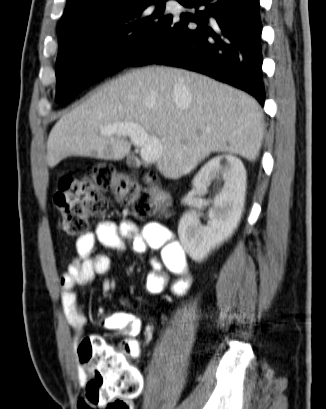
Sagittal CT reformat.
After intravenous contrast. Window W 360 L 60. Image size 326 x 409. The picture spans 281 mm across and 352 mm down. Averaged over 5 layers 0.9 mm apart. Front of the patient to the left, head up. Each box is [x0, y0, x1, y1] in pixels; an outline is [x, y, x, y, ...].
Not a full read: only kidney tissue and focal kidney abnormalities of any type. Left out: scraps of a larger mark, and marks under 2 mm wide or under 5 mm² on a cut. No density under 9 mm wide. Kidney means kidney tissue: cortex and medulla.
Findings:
The right renal parenchyma is at [176, 152, 248, 263].
9 x 8 mm lesion of the right kidney, upper pole, at [218, 156, 230, 168].